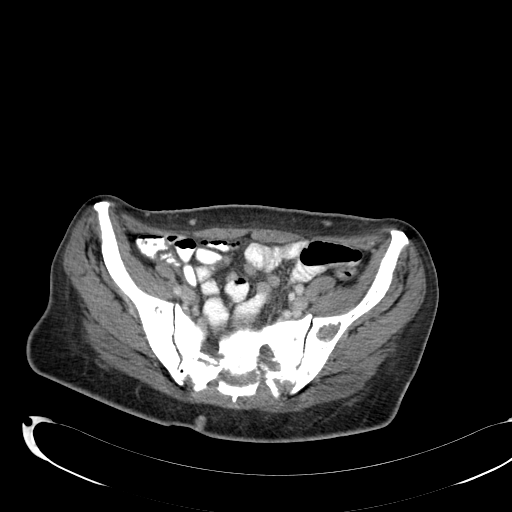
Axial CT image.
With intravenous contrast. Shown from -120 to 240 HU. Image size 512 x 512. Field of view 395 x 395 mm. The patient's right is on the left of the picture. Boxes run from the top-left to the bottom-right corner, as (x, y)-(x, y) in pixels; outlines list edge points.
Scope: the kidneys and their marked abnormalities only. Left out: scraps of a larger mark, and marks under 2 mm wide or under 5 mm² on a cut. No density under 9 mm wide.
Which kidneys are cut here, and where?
No kidney is on this slice, which lies about 6 cm below the level of the kidneys.
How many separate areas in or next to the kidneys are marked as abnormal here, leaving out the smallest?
None.